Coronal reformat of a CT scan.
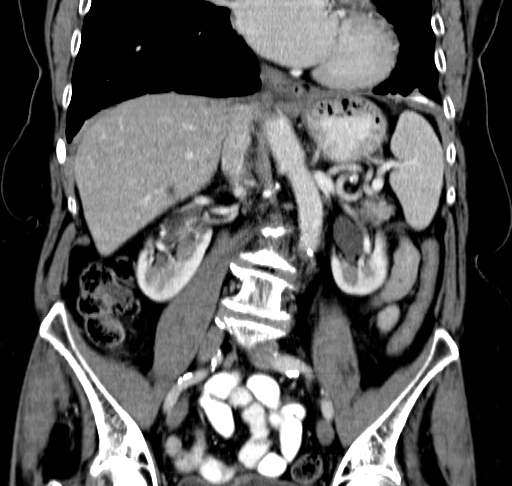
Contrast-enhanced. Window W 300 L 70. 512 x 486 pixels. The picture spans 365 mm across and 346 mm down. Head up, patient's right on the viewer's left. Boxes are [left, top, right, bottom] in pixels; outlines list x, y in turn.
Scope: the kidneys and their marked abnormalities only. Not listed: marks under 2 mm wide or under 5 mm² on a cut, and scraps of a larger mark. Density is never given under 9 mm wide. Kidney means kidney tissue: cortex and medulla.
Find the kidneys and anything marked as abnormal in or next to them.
The right renal parenchyma is at [134, 222, 213, 304]. Left kidney tissue: [329, 231, 389, 298].
No focal abnormality is marked in the left kidney on this image.